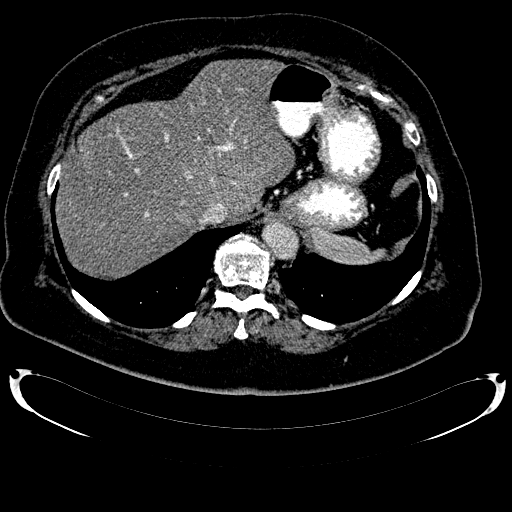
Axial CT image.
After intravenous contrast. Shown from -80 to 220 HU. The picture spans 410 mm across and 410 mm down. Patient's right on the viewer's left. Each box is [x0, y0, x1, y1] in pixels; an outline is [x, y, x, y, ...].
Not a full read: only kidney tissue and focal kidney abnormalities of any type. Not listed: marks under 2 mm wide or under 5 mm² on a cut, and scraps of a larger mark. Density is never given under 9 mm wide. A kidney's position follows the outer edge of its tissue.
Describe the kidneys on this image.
The slice lies above the level of the kidney, by about 6 cm; no kidney tissue is cut.